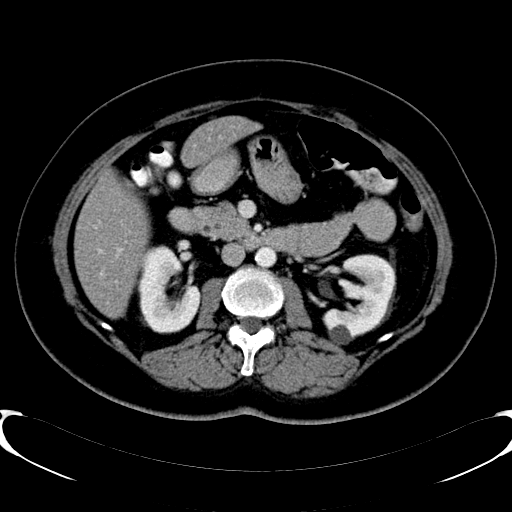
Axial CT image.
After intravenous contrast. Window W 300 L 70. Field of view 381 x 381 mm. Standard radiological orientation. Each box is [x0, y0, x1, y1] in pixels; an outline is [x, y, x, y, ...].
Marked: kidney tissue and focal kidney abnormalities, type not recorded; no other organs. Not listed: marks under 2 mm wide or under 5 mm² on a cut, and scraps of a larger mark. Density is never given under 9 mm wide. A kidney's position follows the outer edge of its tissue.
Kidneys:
Right kidney [139, 245, 203, 334]. Left kidney tissue: outline [361, 255, 374, 255, 376, 257, 384, 259, 391, 266, 395, 274, 395, 283, 390, 299, 387, 303, 386, 311, 381, 321, 373, 329, 363, 333, 353, 339, 350, 332, 342, 324, 340, 324, 332, 329, 328, 329, 328, 326, 325, 323, 324, 317, 325, 314, 331, 310, 334, 309, 346, 311, 348, 309, 355, 307, 362, 301, 360, 299, 355, 297, 349, 298, 345, 294, 345, 287, 347, 284, 353, 283, 356, 285, 362, 285, 363, 281, 355, 274, 346, 272, 344, 268, 345, 262, 349, 258, 359, 257], cut through its middle third.
| Finding | Site and notes | Size | Density | Location |
|---|---|---|---|---|
| abnormality, left kidney | posteromedial part | 20 mm | mean about 20 HU, close to water in density, hypodense to the adjacent parenchyma (160 HU) | [327, 323, 354, 346] |
No focal abnormality is marked in the right kidney on this image.